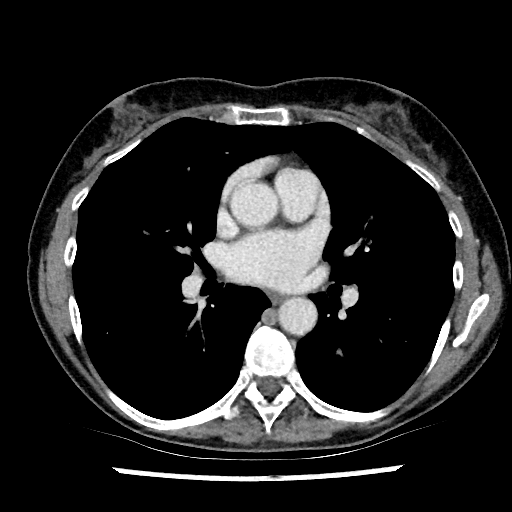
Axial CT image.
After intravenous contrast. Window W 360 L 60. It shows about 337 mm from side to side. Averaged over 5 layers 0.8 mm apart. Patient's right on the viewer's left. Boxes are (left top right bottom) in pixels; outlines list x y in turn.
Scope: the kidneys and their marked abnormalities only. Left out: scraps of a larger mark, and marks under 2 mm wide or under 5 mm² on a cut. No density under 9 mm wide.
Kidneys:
The slice lies above the level of the kidneys, by about 13 cm; no kidney tissue is cut.